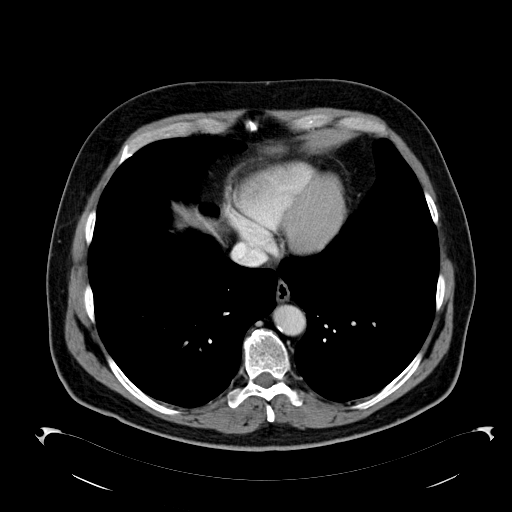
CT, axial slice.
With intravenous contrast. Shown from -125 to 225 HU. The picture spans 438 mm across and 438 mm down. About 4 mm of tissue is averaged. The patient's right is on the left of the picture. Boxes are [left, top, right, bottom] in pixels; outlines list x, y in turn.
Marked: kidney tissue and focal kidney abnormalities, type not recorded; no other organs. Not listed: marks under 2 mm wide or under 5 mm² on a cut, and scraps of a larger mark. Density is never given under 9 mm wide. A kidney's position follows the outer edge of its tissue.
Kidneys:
No kidney is on this slice, which lies roughly 8 cm above the level of the kidneys.